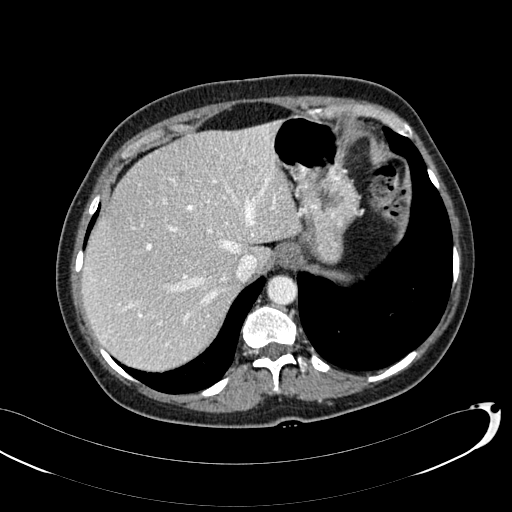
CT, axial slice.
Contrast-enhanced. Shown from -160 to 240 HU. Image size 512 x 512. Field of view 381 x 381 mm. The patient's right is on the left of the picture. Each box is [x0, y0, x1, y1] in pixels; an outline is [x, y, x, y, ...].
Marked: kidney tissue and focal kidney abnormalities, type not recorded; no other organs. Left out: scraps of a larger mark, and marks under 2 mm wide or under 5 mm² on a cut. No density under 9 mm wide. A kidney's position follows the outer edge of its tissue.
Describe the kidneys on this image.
This slice is roughly 5 cm above the level of the kidneys and shows no kidney.